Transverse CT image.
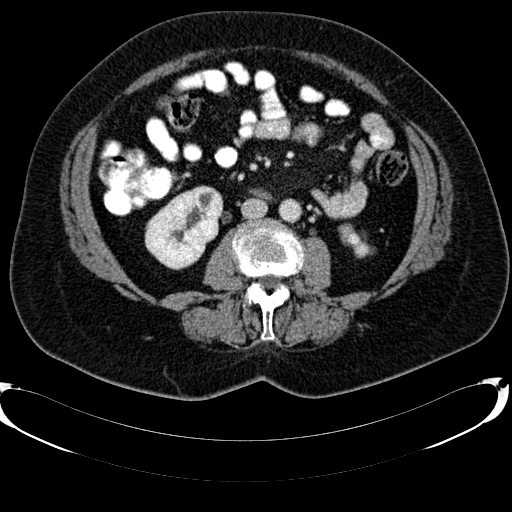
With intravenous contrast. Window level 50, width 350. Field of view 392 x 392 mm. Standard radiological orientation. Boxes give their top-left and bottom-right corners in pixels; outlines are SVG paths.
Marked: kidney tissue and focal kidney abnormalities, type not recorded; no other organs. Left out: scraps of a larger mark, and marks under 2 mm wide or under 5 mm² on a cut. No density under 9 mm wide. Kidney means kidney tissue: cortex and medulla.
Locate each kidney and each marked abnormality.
Right kidney x1=144 y1=185 x2=224 y2=271, at the level of its lower pole. Left kidney tissue: x1=340 y1=223 x2=374 y2=258, at the level of its lower pole.
- The right kidney has a lesion of 12 by 9 mm, anteromedial part, at x1=198 y1=192 x2=213 y2=207; about 15 HU inside, near water density, hypodense to the adjacent parenchyma (150 HU).
The left kidney shows no marked lesion here.